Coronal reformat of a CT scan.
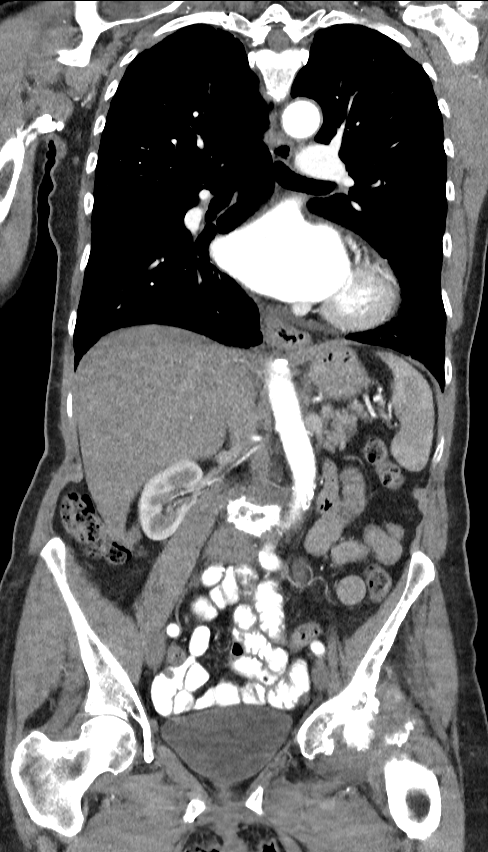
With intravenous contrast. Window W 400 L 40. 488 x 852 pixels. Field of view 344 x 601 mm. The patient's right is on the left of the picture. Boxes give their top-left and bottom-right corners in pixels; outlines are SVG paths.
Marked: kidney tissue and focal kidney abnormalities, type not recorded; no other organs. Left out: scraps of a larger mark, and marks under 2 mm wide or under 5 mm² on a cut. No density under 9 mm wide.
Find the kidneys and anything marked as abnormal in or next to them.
The right renal parenchyma is at x1=138 y1=460 x2=204 y2=542. No left kidney on this image.
The right kidney shows no marked lesion here.